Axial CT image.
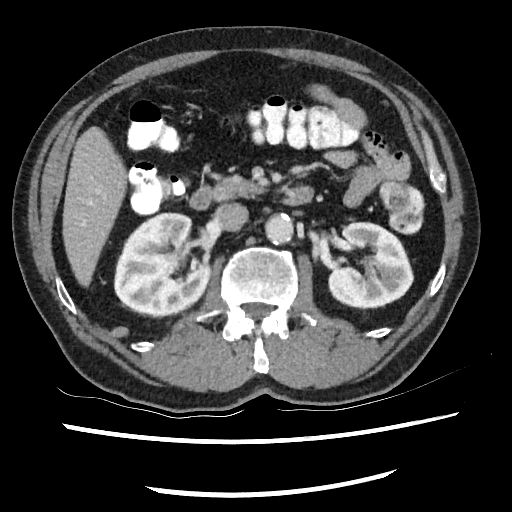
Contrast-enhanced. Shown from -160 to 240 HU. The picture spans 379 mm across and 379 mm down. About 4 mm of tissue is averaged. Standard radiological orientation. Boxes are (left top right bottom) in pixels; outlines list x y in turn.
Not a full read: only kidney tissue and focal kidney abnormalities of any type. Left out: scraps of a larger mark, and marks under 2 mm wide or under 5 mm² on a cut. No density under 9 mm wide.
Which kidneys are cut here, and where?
The right renal parenchyma is at (113 211 212 318). The left renal parenchyma is at (326 220 416 310), cut through its middle third.
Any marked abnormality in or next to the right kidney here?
No. No abnormality is recorded in the right kidney on this cut.
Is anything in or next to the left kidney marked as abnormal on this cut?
No. No focal abnormality is marked in the left kidney on this image.